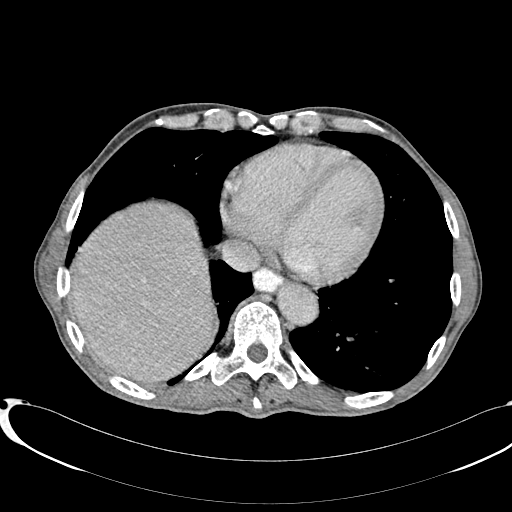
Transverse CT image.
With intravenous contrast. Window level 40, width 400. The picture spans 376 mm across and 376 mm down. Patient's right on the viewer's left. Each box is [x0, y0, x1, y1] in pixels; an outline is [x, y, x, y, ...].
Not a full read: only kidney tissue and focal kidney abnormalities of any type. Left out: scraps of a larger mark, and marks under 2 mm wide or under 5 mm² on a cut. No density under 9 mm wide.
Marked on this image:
No kidney is on this slice, which lies about 5 cm above the level of the kidneys.